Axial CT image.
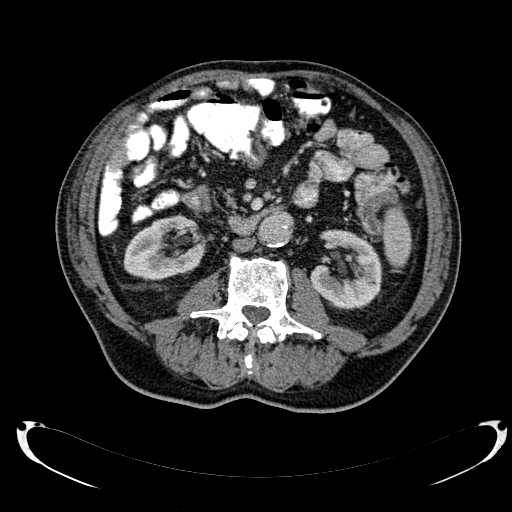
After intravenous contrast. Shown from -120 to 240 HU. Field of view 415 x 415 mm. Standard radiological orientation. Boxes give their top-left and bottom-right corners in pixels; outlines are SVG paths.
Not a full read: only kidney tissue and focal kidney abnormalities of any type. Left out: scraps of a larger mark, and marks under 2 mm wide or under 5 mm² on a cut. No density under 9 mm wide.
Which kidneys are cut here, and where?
Right kidney tissue: outline M175 216H182L189 220H193L195 222V228L176 229L170 232L163 241V252L165 255L169 257H176L187 252L192 246L204 242L205 248L199 265L189 272L174 275L161 280L143 279L139 276H135L128 273L125 270L124 261L127 248L133 239V236L149 227L159 219H168Z. Left kidney tissue: outline M326 231H345L353 233L356 236L368 242L373 247L375 252L378 254L381 264L380 291L379 294L375 297V299L368 306L359 308H339L333 306L330 302L318 294V292L313 287L311 274L317 266H327L329 272L333 277L340 281L352 280L356 278L357 275L360 273L357 254L352 249H347L324 242L321 239V234Z, cut through its interpolar region.
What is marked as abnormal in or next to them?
- Abnormality of the left kidney, at x1=372 y1=280 x2=378 y2=285; smaller than 5 mm in this plane.
No focal abnormality is marked in the right kidney on this image.